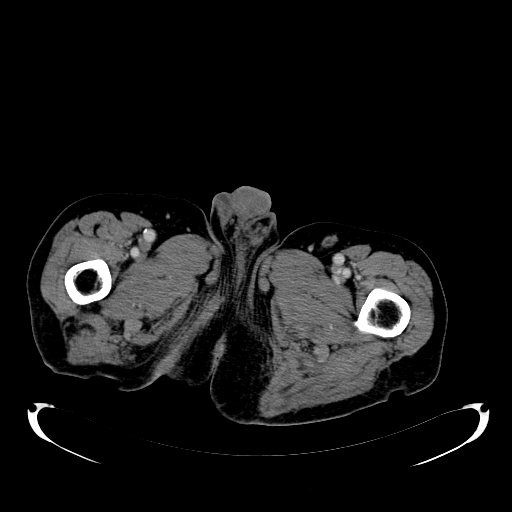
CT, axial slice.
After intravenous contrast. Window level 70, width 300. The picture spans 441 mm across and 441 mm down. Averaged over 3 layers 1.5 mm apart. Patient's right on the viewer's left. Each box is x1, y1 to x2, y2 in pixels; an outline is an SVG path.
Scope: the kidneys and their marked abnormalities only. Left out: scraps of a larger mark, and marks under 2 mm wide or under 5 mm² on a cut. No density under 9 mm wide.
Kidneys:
No kidney is on this slice, which lies roughly 21 cm below the level of the kidneys.